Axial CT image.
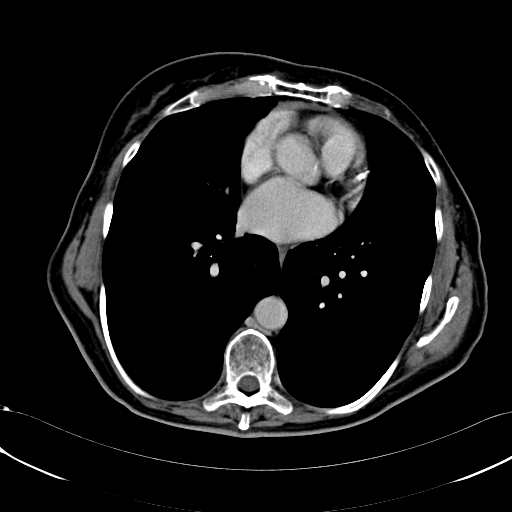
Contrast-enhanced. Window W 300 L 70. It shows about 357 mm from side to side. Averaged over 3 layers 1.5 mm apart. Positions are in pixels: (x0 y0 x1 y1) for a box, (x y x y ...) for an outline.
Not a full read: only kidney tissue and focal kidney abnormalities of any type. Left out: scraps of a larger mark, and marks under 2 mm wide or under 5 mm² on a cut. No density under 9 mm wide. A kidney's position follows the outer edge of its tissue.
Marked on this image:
The slice lies above the level of the kidneys, by roughly 14 cm; no kidney tissue is cut.